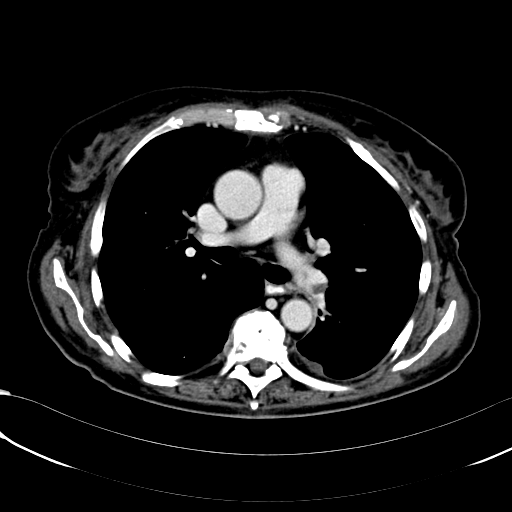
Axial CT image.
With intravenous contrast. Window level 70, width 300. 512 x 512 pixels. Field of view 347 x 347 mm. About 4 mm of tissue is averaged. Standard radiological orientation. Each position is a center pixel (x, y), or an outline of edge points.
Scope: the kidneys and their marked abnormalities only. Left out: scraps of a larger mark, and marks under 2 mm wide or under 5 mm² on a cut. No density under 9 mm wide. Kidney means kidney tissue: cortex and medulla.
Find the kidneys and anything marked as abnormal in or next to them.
This slice is about 12 cm above the level of the kidneys and shows no kidney.